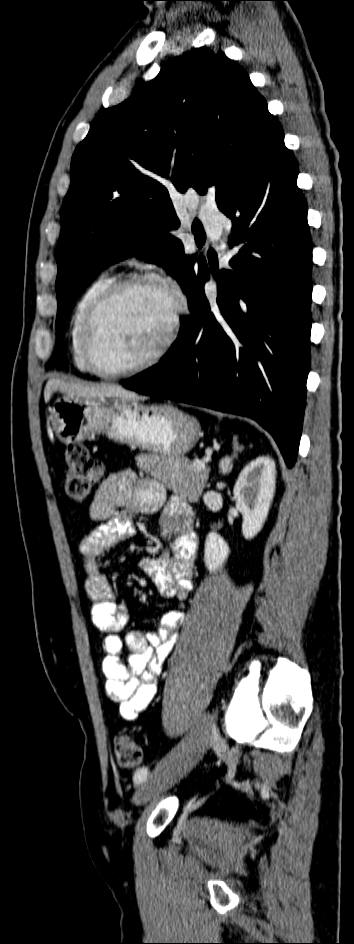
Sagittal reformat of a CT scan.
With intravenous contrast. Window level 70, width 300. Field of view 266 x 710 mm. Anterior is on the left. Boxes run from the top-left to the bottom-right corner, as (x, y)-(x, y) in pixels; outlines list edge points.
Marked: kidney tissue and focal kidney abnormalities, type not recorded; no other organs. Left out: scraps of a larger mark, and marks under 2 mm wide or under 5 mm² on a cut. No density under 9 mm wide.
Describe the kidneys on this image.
Left kidney tissue: in two parts, outline (209, 533) (218, 533) (224, 537) (227, 543) (227, 548) (228, 549) (225, 560) (225, 564) (214, 570) (209, 570) (204, 564) (205, 539) (208, 536) and outline (258, 455) (269, 455) (275, 462) (274, 491) (270, 505) (266, 512) (267, 520) (264, 522) (259, 531) (253, 537) (246, 537) (244, 536) (242, 529) (244, 518) (240, 510) (235, 506) (234, 487) (240, 473).
The left kidney shows no marked focal lesion here.